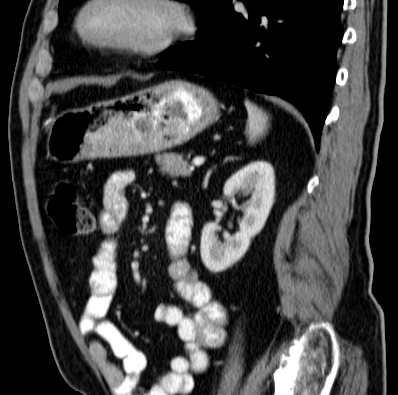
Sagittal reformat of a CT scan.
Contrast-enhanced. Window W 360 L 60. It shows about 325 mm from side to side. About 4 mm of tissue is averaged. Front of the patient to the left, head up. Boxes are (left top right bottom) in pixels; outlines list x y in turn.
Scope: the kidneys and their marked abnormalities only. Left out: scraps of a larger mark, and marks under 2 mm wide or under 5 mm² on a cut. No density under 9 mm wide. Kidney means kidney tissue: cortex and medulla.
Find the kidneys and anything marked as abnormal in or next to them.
Left kidney (198 158 277 275).
No focal abnormality is marked in the left kidney on this image.